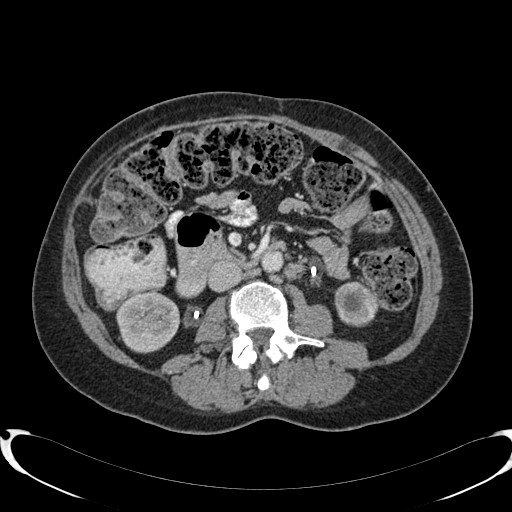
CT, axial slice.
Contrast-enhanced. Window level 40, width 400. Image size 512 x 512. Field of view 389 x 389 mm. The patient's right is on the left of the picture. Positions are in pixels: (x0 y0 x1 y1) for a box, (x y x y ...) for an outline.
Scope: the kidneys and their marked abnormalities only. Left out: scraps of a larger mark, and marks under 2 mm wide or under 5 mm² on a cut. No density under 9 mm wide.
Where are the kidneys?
Right kidney tissue: outline (143 293 161 294 161 296 171 303 175 304 173 306 175 308 177 306 179 311 179 328 174 337 168 344 152 351 134 350 124 340 119 331 118 326 119 309 131 298 139 296), at the level of its lower pole. Left kidney tissue: outline (353 282 361 283 369 288 371 293 375 296 376 302 378 303 378 311 375 313 372 320 362 326 346 324 344 321 342 321 340 316 338 315 337 308 335 306 336 292 338 288 346 283); the slice crosses its lower pole.
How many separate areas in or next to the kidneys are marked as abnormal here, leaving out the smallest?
None.
No focal abnormality is recorded in either kidney on this cut.